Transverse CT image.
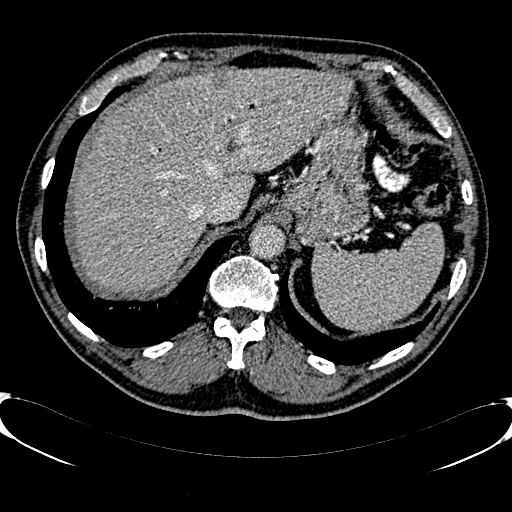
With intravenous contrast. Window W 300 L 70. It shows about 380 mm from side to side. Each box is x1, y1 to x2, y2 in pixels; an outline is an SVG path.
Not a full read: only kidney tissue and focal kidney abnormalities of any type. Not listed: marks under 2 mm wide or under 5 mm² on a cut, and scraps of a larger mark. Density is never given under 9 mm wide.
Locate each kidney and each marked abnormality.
No kidney is on this slice, which lies roughly 3 cm above the level of the kidneys.